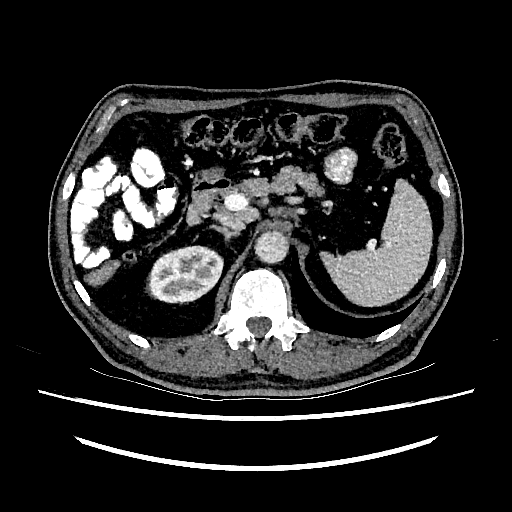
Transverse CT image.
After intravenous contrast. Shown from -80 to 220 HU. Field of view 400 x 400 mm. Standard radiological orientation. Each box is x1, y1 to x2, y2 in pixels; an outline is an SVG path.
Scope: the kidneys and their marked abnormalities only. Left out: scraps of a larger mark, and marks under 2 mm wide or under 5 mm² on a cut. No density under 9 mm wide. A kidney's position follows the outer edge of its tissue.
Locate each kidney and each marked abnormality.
Right kidney x1=147 y1=245 x2=225 y2=305, at the level of its upper pole. No left kidney on this image.
The right kidney shows no marked focal abnormality here.